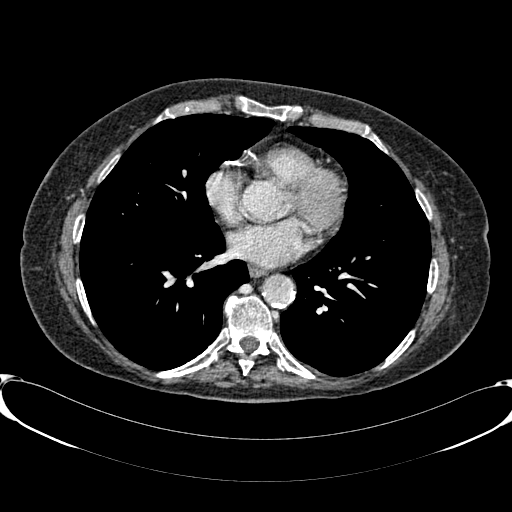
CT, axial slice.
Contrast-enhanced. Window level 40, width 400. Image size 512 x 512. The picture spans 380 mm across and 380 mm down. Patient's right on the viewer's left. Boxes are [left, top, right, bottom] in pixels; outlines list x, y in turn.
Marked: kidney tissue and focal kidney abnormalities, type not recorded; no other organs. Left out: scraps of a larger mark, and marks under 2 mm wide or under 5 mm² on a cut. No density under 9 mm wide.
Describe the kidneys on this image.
This slice is about 14 cm above the level of the kidney and shows no kidney.